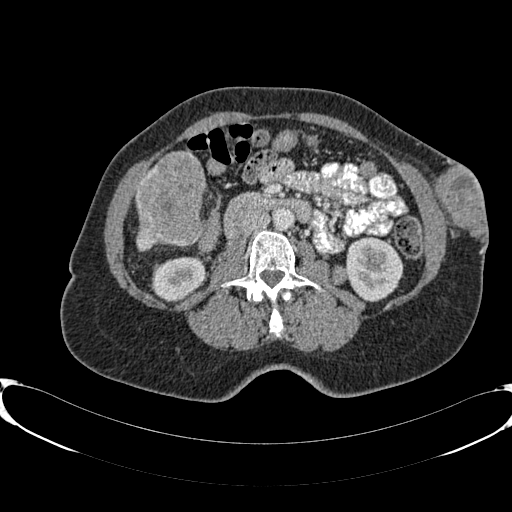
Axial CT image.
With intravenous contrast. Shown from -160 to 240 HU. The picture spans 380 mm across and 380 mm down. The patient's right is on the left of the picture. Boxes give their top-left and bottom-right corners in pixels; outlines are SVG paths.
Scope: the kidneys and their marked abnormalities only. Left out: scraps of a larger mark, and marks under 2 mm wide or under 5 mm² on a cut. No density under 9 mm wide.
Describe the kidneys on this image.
Right kidney tissue: outline M181 257H198L200 260H202L203 264L205 265L206 271L205 280L197 290L192 292L186 298L179 300L178 302H168L167 300L160 298L155 294L154 289L152 288V284L154 283V274L156 269L160 265L170 260L180 259Z, cut through its lower pole. Left kidney tissue: outline M364 237L379 238L380 240L385 241L386 243L391 245L395 249L403 263L402 279L397 284L395 291L392 292L387 298L378 300L377 302H368L367 300L362 299L360 296H358L356 292L353 290L352 285L350 284L348 279L346 278L345 265L346 259L348 258V249L354 241L360 240Z, cut through its lower pole.
No focal abnormality is marked in either kidney on this image.